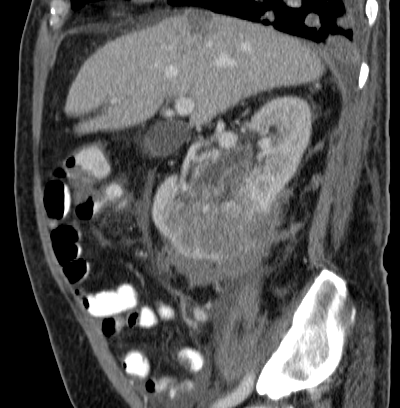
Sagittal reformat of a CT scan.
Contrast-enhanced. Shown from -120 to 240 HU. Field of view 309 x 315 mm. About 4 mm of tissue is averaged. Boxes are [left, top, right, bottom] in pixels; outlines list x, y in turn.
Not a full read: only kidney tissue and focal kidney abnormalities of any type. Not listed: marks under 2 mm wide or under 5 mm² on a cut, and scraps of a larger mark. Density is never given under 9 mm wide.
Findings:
Right kidney tissue: in two parts, outline [173, 175, 180, 175, 204, 187, 206, 189, 205, 191, 207, 193, 206, 196, 202, 197, 201, 200, 192, 200, 190, 196, 199, 195, 198, 191, 181, 191, 176, 195, 179, 202, 175, 202, 173, 204, 167, 204, 164, 208, 152, 211, 153, 199, 157, 189, 167, 179] and outline [283, 95, 294, 95, 306, 101, 309, 105, 312, 116, 310, 140, 302, 157, 300, 166, 296, 174, 289, 182, 290, 187, 288, 189, 282, 189, 280, 191, 280, 194, 274, 197, 274, 200, 270, 203, 268, 208, 259, 208, 255, 206, 251, 202, 251, 197, 249, 195, 223, 195, 213, 192, 212, 189, 235, 189, 244, 185, 257, 175, 258, 172, 267, 163, 274, 148, 282, 139, 283, 135, 278, 132, 278, 128, 275, 126, 255, 129, 253, 126, 253, 116, 259, 109, 268, 102, 276, 97].
Lesion of the right kidney, 11.9 x 8.1 cm, outline [289, 188, 295, 189, 292, 196, 283, 205, 285, 207, 285, 210, 282, 212, 284, 220, 279, 225, 279, 227, 285, 230, 295, 229, 296, 232, 291, 235, 288, 241, 275, 241, 272, 245, 270, 245, 264, 250, 262, 251, 266, 253, 267, 258, 261, 260, 263, 264, 258, 268, 250, 271, 244, 278, 236, 280, 226, 280, 221, 283, 211, 284, 207, 286, 190, 285, 188, 284, 188, 281, 184, 276, 176, 276, 172, 278, 167, 277, 173, 273, 174, 266, 170, 264, 161, 264, 158, 259, 162, 259, 164, 257, 162, 251, 162, 242, 164, 239, 162, 232, 157, 228, 157, 225, 154, 221, 155, 217, 153, 212, 155, 210, 163, 208, 165, 204, 172, 204, 174, 202, 185, 202, 187, 200, 200, 200, 201, 197, 207, 193, 205, 190, 217, 192, 220, 194, 249, 194, 251, 195, 250, 199, 255, 205, 260, 208, 267, 208, 274, 198, 274, 195, 280, 193, 280, 189]; attenuation near 55 HU, hypodense to the adjacent parenchyma (105 HU).